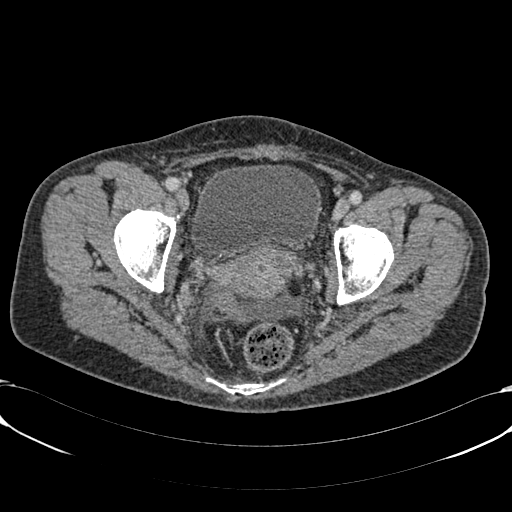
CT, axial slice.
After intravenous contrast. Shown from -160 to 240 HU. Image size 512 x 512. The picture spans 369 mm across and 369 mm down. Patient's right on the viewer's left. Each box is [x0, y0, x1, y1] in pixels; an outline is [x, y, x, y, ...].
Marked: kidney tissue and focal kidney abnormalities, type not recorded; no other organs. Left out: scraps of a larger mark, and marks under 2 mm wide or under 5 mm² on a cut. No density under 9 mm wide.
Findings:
The slice lies below the level of the kidneys, by about 14 cm; no kidney tissue is cut.